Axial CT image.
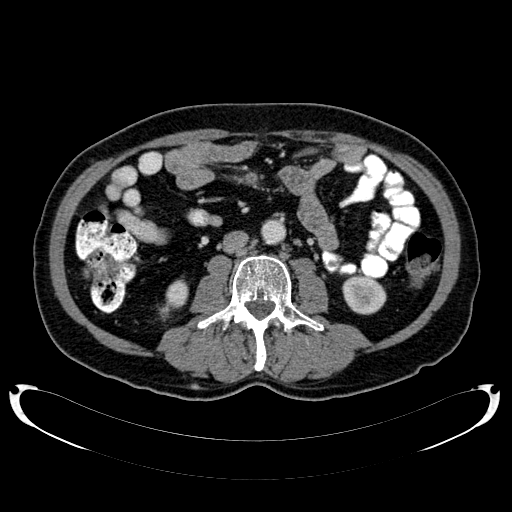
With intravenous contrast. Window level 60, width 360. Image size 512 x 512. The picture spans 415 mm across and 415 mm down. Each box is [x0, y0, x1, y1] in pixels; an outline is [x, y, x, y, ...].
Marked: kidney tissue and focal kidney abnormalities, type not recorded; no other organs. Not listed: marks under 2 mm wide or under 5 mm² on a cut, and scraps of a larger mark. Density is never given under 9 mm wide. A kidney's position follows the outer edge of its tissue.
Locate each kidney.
The right renal parenchyma is at [165, 279, 190, 307], cut through its lower third. Left kidney tissue: [341, 274, 388, 317]; the slice crosses its lower third.
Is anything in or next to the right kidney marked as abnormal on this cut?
No. No abnormality is recorded in the right kidney on this cut.
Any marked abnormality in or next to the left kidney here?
No. No abnormality is recorded in the left kidney on this cut.